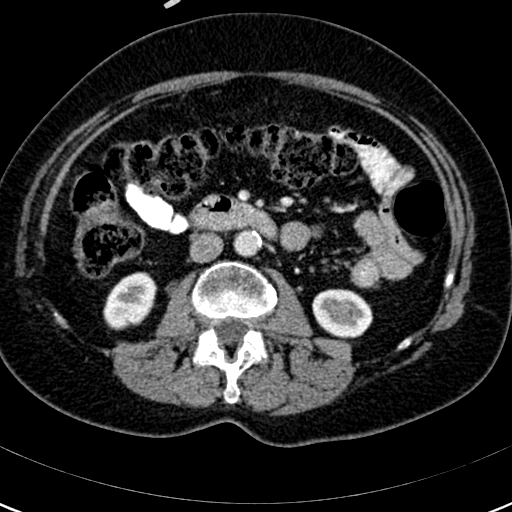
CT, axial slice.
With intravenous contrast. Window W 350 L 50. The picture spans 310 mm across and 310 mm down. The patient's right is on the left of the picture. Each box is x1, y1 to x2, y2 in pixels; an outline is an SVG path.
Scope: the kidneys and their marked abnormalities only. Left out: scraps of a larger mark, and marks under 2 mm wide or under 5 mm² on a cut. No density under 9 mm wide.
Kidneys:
Right kidney tissue: outline M134 273L147 274L153 281L154 295L152 305L148 314L139 322H132L128 327L113 326L106 321V308L112 292L124 279H126L131 274Z, at the level of its lower pole. Left kidney tissue: outline M327 291H348L357 294L369 306L371 310V323L361 335H337L326 330L317 321L314 314V303L322 293Z, at the level of its lower pole.
No focal abnormality is marked in either kidney on this image.